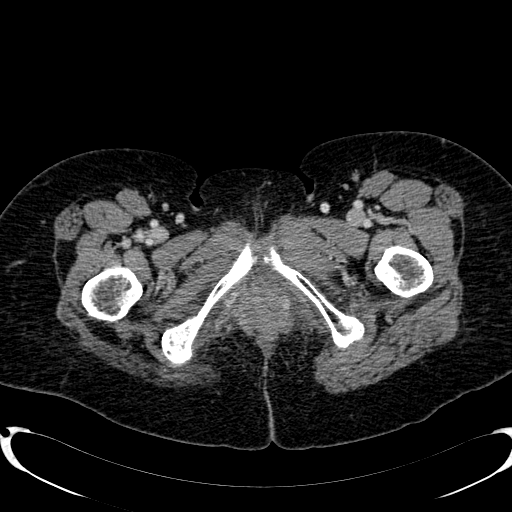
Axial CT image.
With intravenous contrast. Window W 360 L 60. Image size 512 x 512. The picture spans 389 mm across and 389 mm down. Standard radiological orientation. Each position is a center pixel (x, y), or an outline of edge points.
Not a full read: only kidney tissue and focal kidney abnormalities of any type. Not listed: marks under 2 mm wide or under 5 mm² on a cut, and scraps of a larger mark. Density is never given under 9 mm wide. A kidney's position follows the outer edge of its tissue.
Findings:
The slice lies below the level of the kidneys, by roughly 23 cm; no kidney tissue is cut.